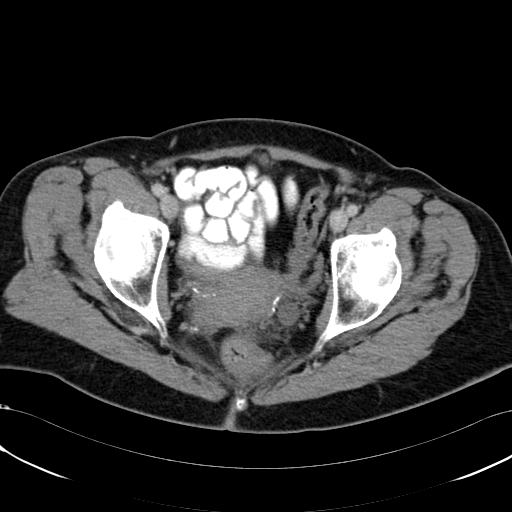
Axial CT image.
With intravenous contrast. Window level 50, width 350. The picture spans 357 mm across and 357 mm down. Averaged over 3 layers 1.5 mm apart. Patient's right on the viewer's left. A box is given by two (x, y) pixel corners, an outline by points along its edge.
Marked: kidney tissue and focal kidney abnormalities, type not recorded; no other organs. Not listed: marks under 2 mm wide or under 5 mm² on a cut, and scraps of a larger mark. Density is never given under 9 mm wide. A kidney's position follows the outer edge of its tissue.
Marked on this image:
This slice is roughly 12 cm below the level of the kidneys and shows no kidney.